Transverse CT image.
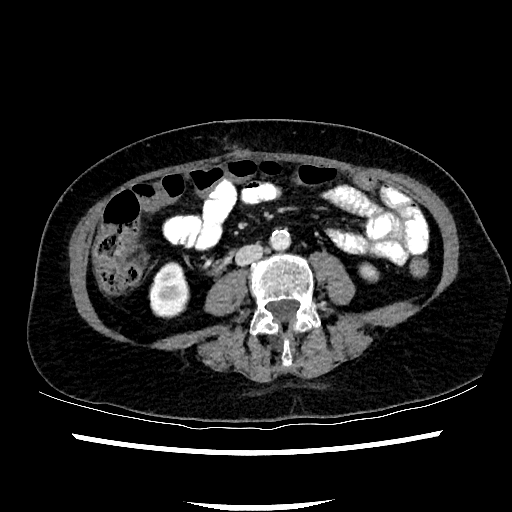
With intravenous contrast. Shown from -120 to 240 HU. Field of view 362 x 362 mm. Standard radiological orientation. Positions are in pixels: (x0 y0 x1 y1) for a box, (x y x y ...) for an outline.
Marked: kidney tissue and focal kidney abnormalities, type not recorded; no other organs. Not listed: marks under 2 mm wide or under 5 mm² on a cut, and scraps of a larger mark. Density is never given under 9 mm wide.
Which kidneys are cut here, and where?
Right kidney tissue: outline (166 265 176 265 181 270 188 293 185 306 176 314 170 316 157 314 153 311 151 305 151 291 155 278), at the level of its lower third. Left kidney tissue: outline (364 265 373 266 377 271 379 277 376 282 370 282 363 277 362 267), cut through its lower third.
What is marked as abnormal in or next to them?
No focal abnormality is marked in either kidney on this image.